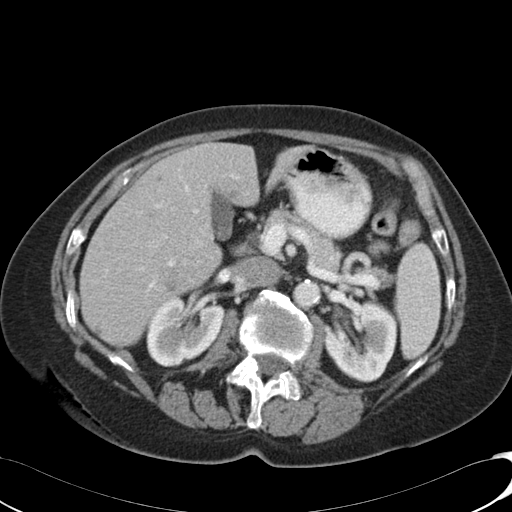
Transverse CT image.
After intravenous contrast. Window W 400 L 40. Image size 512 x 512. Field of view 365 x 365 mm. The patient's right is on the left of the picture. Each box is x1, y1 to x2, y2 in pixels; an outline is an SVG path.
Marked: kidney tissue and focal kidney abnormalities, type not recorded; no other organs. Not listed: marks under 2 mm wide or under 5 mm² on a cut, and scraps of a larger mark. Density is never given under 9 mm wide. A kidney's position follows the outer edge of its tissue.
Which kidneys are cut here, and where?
The right renal parenchyma is at x1=145 y1=295 x2=226 y2=368. Left kidney tissue: x1=322 y1=302 x2=399 y2=384; the slice crosses its mid portion.
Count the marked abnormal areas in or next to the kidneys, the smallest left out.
None to list on this cut.
No lesion is recorded in the left kidney on this cut.